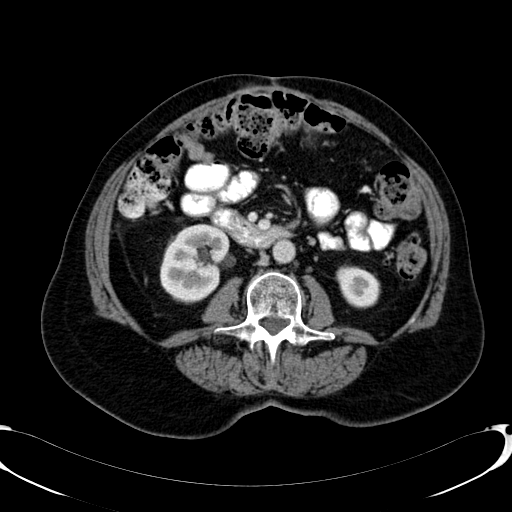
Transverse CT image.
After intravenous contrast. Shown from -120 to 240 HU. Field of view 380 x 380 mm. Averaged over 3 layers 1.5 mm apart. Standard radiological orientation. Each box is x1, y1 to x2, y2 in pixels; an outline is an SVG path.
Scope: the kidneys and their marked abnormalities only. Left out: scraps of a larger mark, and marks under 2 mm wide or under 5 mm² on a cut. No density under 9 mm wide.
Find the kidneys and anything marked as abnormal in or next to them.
Right kidney x1=158 y1=222 x2=231 y2=305. The left renal parenchyma is at x1=335 y1=265 x2=382 y2=309; the slice crosses its lower pole.
No focal abnormality is marked in either kidney on this image.